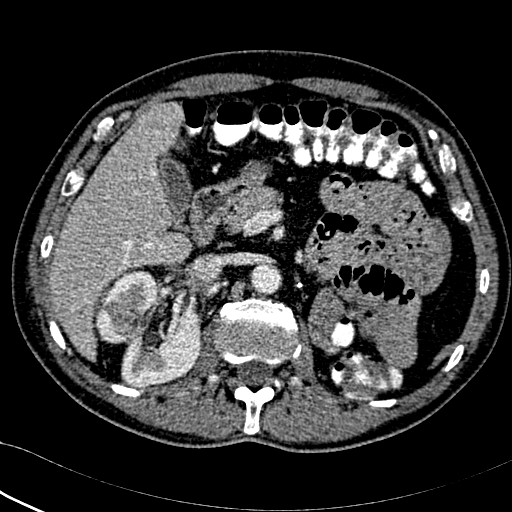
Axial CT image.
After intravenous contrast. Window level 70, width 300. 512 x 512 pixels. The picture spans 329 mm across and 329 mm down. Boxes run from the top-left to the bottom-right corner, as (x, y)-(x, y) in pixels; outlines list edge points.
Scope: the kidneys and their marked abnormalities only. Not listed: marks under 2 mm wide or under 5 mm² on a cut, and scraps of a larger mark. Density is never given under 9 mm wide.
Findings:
Right kidney tissue: (97, 271)-(202, 389). There is no left kidney.
No focal abnormality is marked in the right kidney on this image.